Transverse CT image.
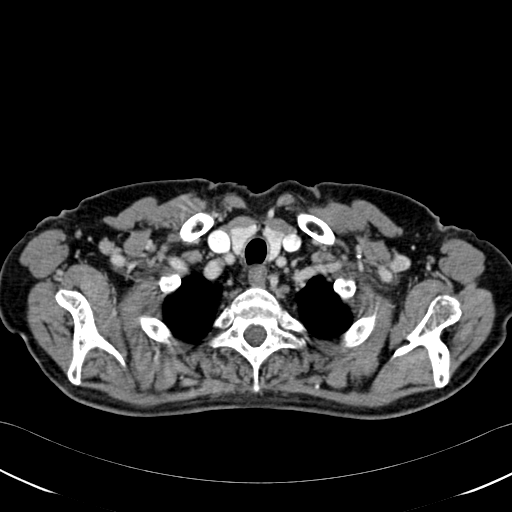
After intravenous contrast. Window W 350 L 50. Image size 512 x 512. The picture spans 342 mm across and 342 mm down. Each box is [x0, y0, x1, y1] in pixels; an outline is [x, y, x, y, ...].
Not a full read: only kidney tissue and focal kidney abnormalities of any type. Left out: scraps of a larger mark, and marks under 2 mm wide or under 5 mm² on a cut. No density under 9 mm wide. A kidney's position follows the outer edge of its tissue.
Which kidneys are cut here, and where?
No kidney is on this slice, which lies roughly 25 cm above the level of the kidneys.
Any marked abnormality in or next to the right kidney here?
No.
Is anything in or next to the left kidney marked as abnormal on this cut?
No.